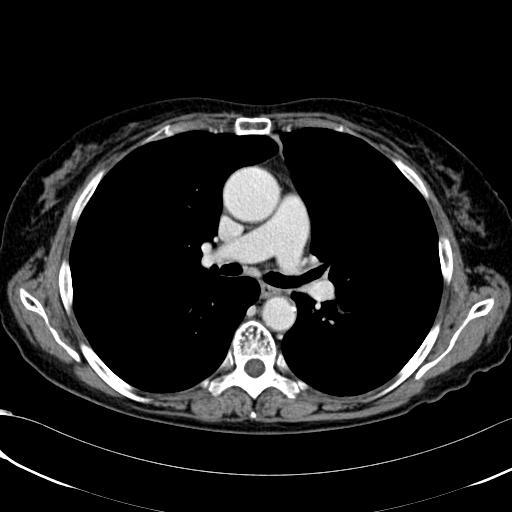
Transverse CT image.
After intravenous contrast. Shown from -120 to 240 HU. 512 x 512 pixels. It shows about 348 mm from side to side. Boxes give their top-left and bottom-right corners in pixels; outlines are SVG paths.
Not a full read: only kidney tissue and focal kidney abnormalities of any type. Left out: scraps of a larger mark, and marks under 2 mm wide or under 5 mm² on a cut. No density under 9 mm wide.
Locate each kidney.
The slice lies above the level of the kidneys, by about 16 cm; no kidney tissue is cut.
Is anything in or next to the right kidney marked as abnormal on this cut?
No.
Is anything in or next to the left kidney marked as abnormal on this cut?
No.